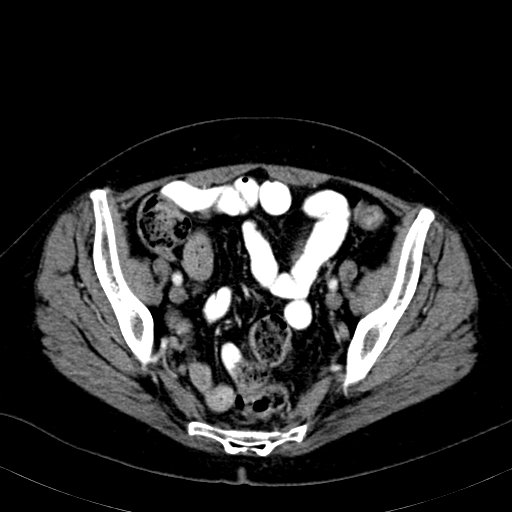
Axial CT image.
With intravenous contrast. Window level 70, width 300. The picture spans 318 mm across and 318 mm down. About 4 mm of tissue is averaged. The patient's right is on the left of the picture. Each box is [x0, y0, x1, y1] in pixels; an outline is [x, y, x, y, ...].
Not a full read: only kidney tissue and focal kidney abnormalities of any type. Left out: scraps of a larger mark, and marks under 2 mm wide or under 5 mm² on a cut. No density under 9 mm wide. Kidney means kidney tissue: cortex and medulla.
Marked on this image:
This slice is about 13 cm below the level of the kidneys and shows no kidney.